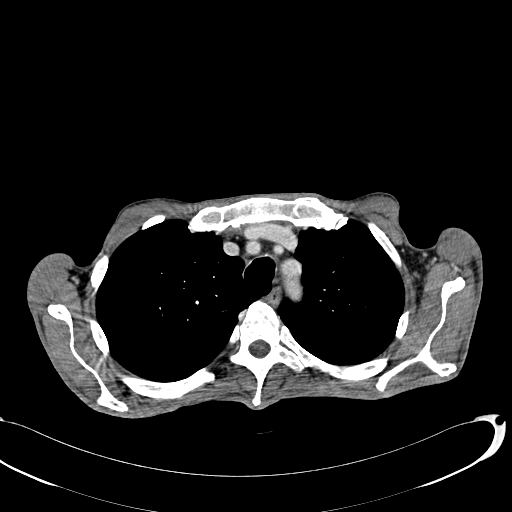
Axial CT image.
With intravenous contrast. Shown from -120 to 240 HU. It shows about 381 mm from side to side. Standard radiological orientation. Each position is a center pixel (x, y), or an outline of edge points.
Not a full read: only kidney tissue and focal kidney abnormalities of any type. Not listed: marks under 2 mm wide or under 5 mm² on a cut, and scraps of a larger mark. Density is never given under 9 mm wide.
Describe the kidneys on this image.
This slice is roughly 27 cm above the level of the kidney and shows no kidney.